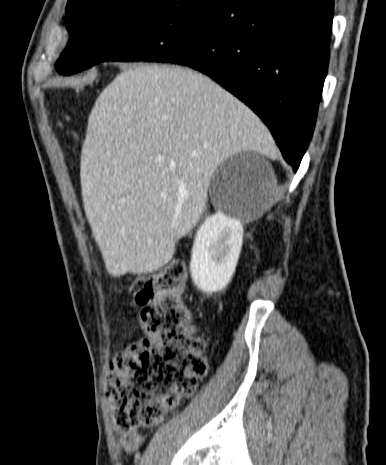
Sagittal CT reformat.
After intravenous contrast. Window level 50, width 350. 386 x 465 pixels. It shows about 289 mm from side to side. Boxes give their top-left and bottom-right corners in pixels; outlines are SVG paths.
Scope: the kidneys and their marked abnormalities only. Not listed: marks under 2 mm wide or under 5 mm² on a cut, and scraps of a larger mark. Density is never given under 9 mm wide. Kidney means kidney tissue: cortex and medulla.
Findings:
Right kidney tissue: outline M212 206L233 218L248 223L245 225L243 228V246L241 248L240 257L237 262L235 272L227 288L220 293L206 295L202 293L192 281L191 272L189 270V263L191 261L193 241L195 239L197 229L207 217L216 213L213 212L211 207Z.
| Finding | Site and notes | Size | Density | Location |
|---|---|---|---|---|
| focal abnormality, right kidney | posterior upper third | 55 x 49 mm | about 30 HU inside, darker than the nearby kidney tissue (about 155 HU) | outline M243 150H253L255 152H261L263 154H266L276 180L275 192L270 205L259 218L249 223H244L234 219L221 211L215 209L211 200L207 196L209 181L217 166L232 154L241 152Z |